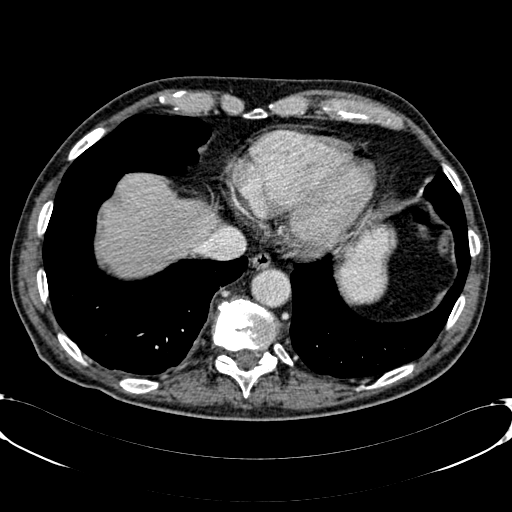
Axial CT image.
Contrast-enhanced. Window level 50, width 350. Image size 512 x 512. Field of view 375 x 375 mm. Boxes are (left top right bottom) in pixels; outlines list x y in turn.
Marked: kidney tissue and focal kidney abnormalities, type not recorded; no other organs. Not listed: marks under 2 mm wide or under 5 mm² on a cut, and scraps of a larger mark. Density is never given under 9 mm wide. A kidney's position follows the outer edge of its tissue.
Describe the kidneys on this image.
The slice lies above the level of the kidneys, by roughly 6 cm; no kidney tissue is cut.